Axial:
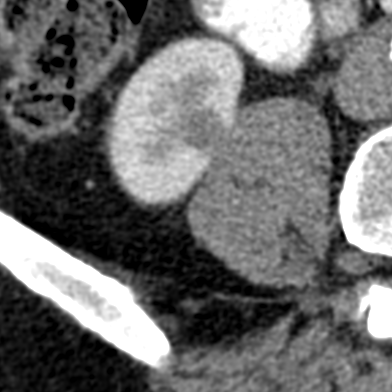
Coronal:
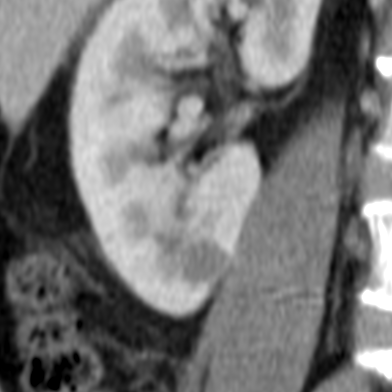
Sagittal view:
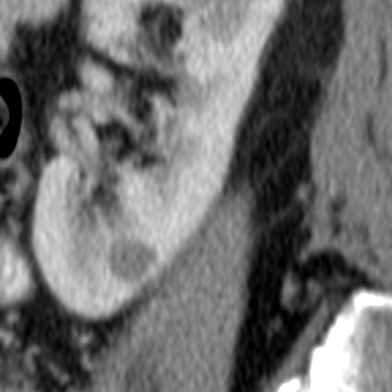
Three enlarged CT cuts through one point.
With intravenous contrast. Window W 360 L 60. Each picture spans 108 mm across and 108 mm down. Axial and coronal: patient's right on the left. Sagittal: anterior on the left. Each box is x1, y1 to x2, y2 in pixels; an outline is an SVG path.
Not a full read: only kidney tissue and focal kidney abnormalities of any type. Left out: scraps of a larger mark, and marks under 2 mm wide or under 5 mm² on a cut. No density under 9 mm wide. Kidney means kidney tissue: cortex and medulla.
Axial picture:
Right kidney tissue: outline M190 38H212L217 43L224 44L226 49L237 54L241 63V92L238 97V113L234 120L226 123L224 116L217 109L201 112L186 127V134L193 147L201 152L216 154L213 163L209 164L208 168L197 176V181L191 190L185 193L180 201L172 204H140L137 198L132 196L126 187L118 182L115 165L110 163V152L107 149L110 139V118L115 115V107L121 93L126 91V85L140 71V66L146 65L155 54L162 49H167L170 44L176 41H186Z, cut through its lower pole.
13 x 11 mm focal abnormality of the right kidney, medial part, at x1=184 y1=107 x2=229 y2=154; about 55 HU inside, hypodense to the adjacent parenchyma (125 HU).
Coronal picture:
Right kidney tissue: outline M115 0H323L314 32L311 57L298 78L285 89L266 90L251 81L242 63L240 22L235 15L225 9L219 11L214 18L202 54L193 60L189 68L177 71L173 77L170 110L159 137V153L163 160L173 158L179 160L184 186L187 189L207 164L209 158L215 154L218 147L230 141L249 146L256 154L259 167L257 192L241 227L235 253L229 259H225L212 239L199 240L190 252L186 269L187 274L197 282H204L209 278L214 280L201 306L191 315L177 320L152 309L146 301L138 298L109 263L96 241L93 225L75 178L71 137V104L74 81L79 60L88 38L99 18Z (cut off by the picture's edge).
- Focal abnormality of the right kidney, medial lower pole, 13 x 10 mm, at x1=184 y1=236 x2=227 y2=285.
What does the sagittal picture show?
Right kidney tissue: in two parts, outline M190 0H291V7L280 13L267 45L262 51L257 78L236 127L225 176L216 192L215 199L203 218L170 262L156 276L147 280L144 277L152 265L151 247L138 239L119 240L112 253L111 262L115 273L125 280L141 279L143 284L113 314L106 318L87 320L75 315L63 306L38 263L33 243V213L44 169L59 153L62 141L65 138L86 139L90 145L91 167L94 174L92 199L97 205L103 206L111 201L121 170L124 167L128 165L145 166L151 162L154 147L162 129L158 117L159 108L161 104L171 99L179 80V46L183 33L184 15L191 5Z and outline M86 0H156L143 7L139 17L138 35L133 42L124 39L105 41L93 34L91 18L86 9Z (partly outside the picture).
12 x 12 mm focal abnormality of the right kidney, lower pole, at x1=109 y1=236 x2=155 y2=283.
The focal abnormality at x1=184 y1=107 x2=229 y2=154 (axial), x1=184 y1=236 x2=227 y2=285 (coronal) and x1=109 y1=236 x2=155 y2=283 (sagittal) is one and the same: right kidney, medial lower pole, transverse 11 mm, AP 12 mm, craniocaudal 12 mm.